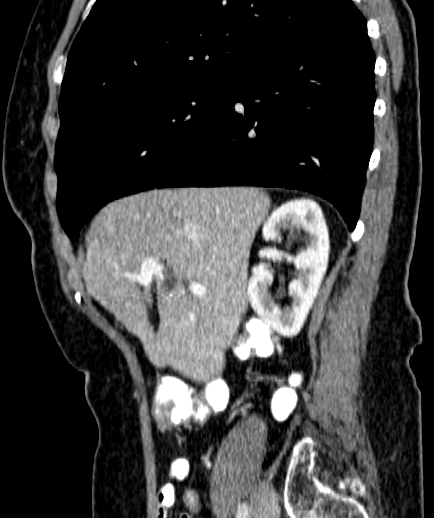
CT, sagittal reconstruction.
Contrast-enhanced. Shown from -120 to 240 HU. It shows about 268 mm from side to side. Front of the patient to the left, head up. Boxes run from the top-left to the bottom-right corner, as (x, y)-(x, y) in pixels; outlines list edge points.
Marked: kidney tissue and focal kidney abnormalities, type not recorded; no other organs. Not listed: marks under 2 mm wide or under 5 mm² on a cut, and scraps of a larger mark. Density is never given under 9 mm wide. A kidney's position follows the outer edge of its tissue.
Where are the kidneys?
Right kidney tissue: outline (302, 194) (308, 195) (318, 205) (318, 208) (326, 222) (327, 232) (329, 234) (329, 257) (327, 259) (326, 272) (324, 274) (323, 281) (319, 288) (318, 294) (311, 306) (310, 311) (306, 315) (303, 327) (297, 333) (295, 333) (289, 338) (283, 338) (272, 328) (268, 328) (266, 322) (256, 313) (251, 306) (251, 300) (248, 296) (248, 290) (250, 288) (250, 282) (253, 278) (253, 275) (274, 275) (274, 281) (269, 288) (269, 292) (274, 302) (282, 309) (288, 308) (292, 302) (292, 298) (290, 296) (290, 285) (295, 280) (297, 275) (295, 261) (301, 249) (305, 246) (308, 235) (299, 224) (294, 224) (292, 228) (283, 229) (277, 237) (275, 243) (268, 243) (264, 240) (263, 228) (267, 219) (269, 219) (277, 209) (291, 199) (298, 199).
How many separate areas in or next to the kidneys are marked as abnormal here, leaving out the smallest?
None.
The right kidney shows no marked lesion here.